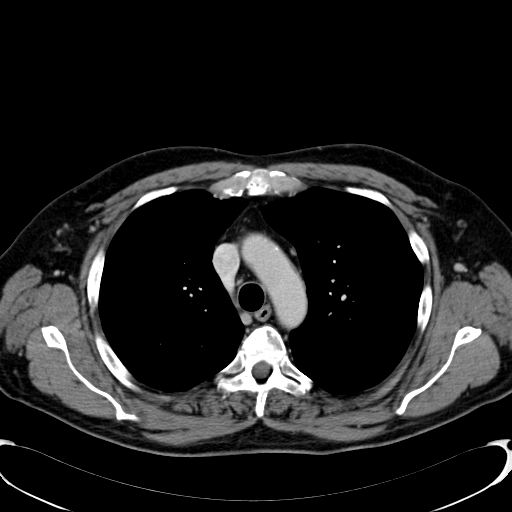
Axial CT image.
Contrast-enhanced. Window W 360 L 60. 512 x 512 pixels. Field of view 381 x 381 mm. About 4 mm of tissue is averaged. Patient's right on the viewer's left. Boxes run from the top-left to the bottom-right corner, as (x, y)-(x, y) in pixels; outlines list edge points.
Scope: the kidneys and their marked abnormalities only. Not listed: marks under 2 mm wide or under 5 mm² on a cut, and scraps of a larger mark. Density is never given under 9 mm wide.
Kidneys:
No kidney is on this slice, which lies about 22 cm above the level of the kidneys.